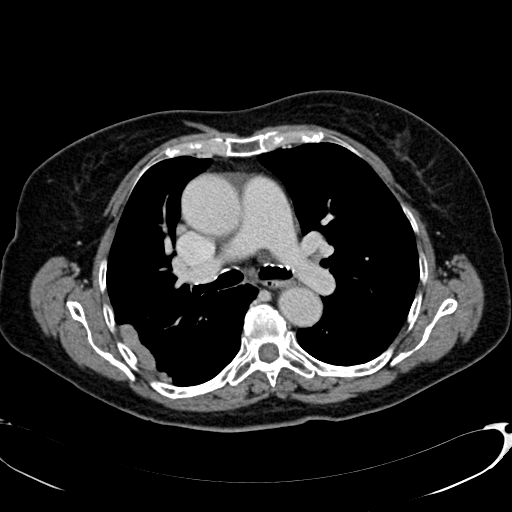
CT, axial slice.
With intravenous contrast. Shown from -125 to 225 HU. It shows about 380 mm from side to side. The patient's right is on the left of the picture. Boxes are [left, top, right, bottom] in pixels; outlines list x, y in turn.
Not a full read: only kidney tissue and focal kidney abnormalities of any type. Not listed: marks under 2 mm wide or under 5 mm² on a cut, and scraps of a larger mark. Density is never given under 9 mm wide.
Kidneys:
No kidney is on this slice, which lies about 16 cm above the level of the kidneys.